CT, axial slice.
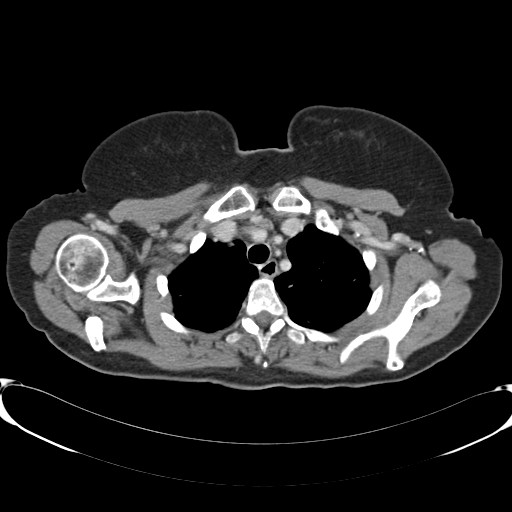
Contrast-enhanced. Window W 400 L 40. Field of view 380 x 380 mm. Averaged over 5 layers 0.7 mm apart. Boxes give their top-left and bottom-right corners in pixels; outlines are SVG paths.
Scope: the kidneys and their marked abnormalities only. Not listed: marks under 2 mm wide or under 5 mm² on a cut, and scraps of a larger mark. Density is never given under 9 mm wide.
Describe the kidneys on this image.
This slice is about 17 cm above the level of the kidneys and shows no kidney.